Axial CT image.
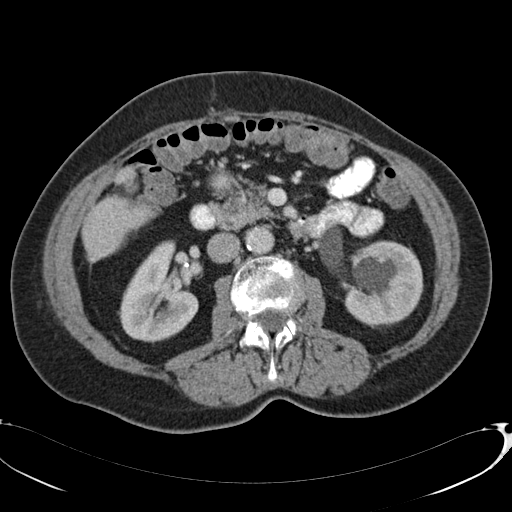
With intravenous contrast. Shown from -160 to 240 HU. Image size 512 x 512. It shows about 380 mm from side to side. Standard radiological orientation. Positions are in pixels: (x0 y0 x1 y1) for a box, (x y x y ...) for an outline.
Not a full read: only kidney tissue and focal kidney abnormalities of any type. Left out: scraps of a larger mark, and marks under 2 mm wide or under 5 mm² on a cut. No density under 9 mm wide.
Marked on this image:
Right kidney tissue: outline (168 241 173 242 175 245 175 251 172 256 170 266 160 286 160 290 153 300 153 303 149 308 149 310 154 316 156 317 166 309 170 296 177 292 187 292 196 297 198 299 198 310 186 326 173 334 168 339 146 340 143 338 130 337 124 328 123 318 121 315 123 300 128 288 138 273 141 265 158 246). Left kidney tissue: outline (378 241 393 241 405 250 413 253 420 262 423 270 423 293 417 305 406 318 403 318 394 324 389 325 373 325 362 323 358 321 348 311 346 307 346 300 352 290 358 290 365 296 384 295 389 290 390 286 396 281 396 269 393 264 387 259 365 258 355 262 356 253 358 251 370 245 374 245 374 242).
No focal lesion is recorded in either kidney on this cut.